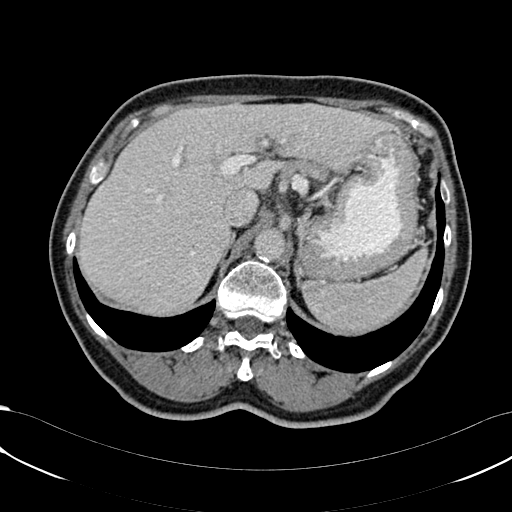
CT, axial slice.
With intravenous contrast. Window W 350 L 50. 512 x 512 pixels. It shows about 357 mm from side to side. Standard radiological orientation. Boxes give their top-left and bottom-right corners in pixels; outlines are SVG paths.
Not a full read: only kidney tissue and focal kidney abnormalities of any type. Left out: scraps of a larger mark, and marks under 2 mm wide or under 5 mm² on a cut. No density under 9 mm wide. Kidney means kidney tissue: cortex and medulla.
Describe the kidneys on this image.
No kidney is on this slice, which lies roughly 3 cm above the level of the kidneys.